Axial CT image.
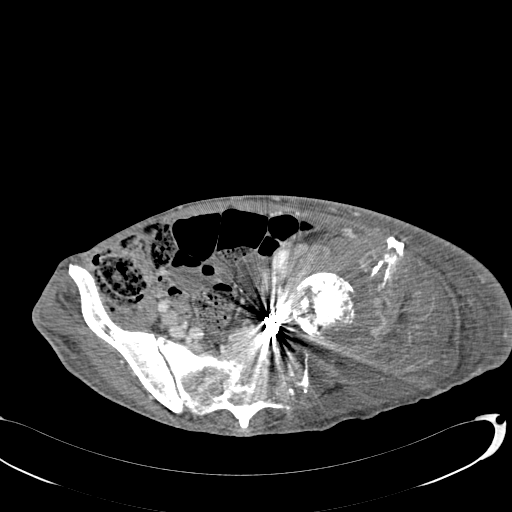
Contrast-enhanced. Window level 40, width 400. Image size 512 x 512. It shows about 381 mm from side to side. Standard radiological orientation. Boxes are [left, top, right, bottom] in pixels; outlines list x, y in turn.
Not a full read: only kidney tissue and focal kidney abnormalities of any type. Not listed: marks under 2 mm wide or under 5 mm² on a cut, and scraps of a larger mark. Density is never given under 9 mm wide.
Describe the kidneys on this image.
No kidney is on this slice, which lies roughly 6 cm below the level of the kidney.